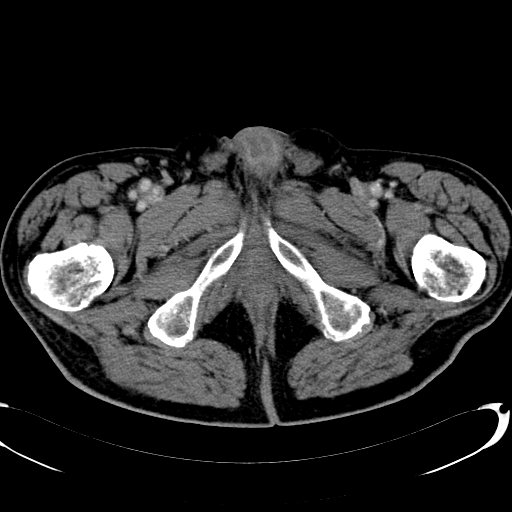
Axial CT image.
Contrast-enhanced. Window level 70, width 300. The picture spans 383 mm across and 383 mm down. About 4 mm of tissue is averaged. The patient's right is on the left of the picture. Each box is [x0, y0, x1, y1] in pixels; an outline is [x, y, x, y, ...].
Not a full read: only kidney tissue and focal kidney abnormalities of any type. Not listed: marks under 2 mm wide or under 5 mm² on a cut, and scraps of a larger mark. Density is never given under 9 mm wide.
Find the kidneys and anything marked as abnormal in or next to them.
This slice is roughly 15 cm below the level of the kidneys and shows no kidney.